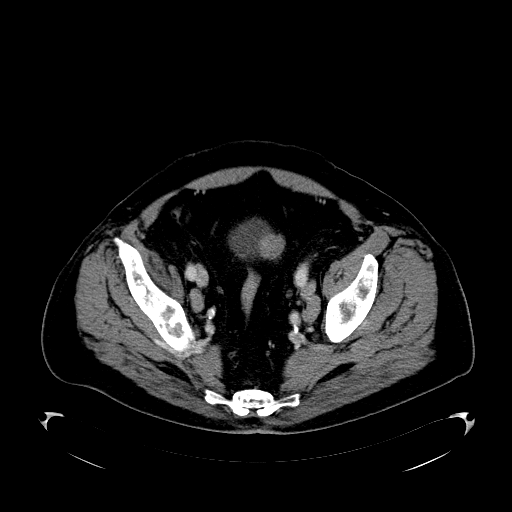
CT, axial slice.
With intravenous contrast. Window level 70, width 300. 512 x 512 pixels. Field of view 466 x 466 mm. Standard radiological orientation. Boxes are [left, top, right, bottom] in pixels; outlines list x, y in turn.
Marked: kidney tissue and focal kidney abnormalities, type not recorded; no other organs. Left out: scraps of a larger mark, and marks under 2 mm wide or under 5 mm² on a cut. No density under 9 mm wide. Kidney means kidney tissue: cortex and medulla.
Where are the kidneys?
The slice lies below the level of the kidneys, by roughly 15 cm; no kidney tissue is cut.
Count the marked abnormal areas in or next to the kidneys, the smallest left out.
None.